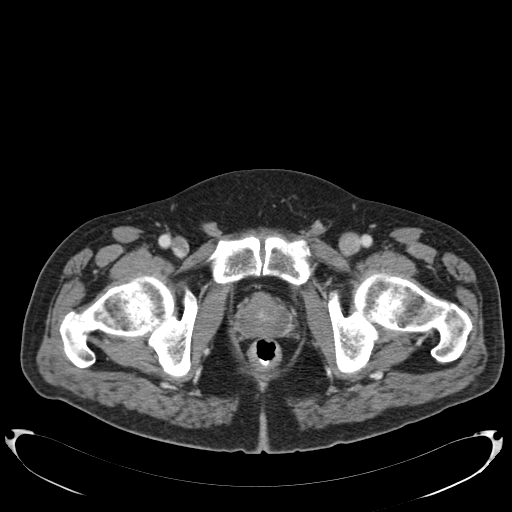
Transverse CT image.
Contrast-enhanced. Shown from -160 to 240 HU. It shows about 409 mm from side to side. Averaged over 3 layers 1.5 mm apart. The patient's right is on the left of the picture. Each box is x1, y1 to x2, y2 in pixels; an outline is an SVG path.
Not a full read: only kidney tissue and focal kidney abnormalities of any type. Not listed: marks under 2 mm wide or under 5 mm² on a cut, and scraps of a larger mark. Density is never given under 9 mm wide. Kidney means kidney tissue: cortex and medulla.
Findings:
No kidney is on this slice, which lies roughly 20 cm below the level of the kidneys.